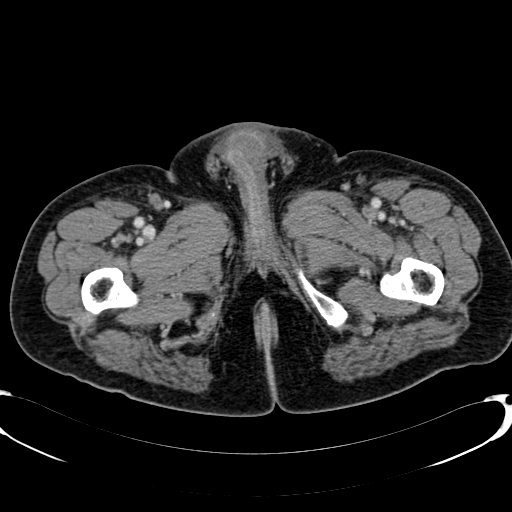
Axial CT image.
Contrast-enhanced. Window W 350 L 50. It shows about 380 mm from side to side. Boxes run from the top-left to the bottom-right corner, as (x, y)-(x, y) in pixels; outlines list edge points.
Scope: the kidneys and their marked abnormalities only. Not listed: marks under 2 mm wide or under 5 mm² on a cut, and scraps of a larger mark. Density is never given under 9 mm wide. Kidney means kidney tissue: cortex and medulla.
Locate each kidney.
No kidney is on this slice, which lies roughly 24 cm below the level of the kidneys.
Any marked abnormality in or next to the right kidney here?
No.
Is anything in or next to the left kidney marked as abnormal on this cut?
No.